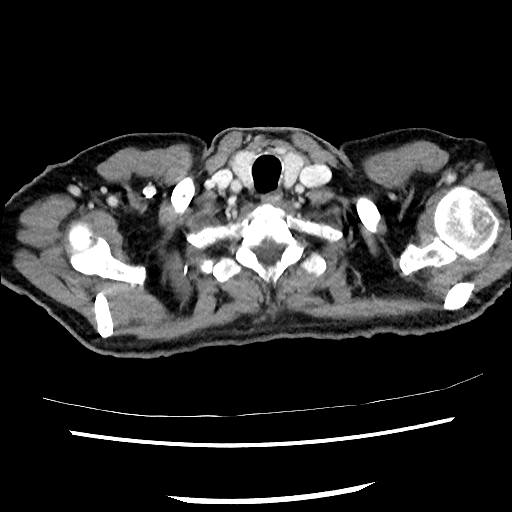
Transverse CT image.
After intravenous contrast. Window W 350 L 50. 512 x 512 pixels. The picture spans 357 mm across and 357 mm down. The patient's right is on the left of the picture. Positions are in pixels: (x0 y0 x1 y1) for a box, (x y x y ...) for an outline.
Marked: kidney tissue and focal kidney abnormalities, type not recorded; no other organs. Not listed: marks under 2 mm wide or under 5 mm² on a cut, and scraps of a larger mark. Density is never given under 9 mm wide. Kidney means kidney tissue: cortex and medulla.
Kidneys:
No kidney is on this slice, which lies roughly 25 cm above the level of the kidneys.